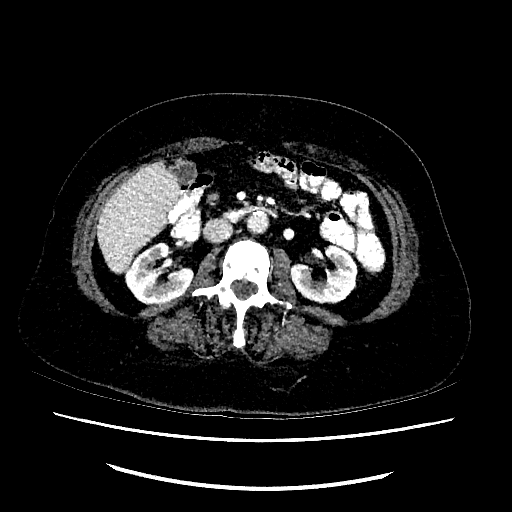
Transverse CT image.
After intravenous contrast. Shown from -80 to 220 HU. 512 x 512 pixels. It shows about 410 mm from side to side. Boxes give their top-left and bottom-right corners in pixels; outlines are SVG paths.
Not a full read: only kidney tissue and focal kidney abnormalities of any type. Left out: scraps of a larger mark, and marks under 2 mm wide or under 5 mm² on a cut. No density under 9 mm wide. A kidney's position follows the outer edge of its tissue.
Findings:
Right kidney tissue: x1=124 y1=241 x2=195 y2=306; the slice crosses its interpolar region. The left renal parenchyma is at x1=289 y1=245 x2=359 y2=305, at the level of its interpolar region.
No focal abnormality is marked in either kidney on this image.